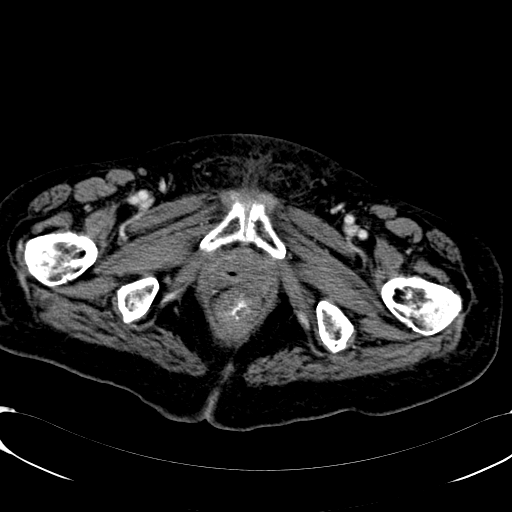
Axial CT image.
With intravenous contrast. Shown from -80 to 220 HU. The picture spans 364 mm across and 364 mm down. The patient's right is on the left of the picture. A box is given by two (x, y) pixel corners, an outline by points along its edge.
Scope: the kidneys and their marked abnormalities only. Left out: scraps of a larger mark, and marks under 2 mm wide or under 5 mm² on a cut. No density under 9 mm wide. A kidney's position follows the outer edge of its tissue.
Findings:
This slice is roughly 18 cm below the level of the kidneys and shows no kidney.